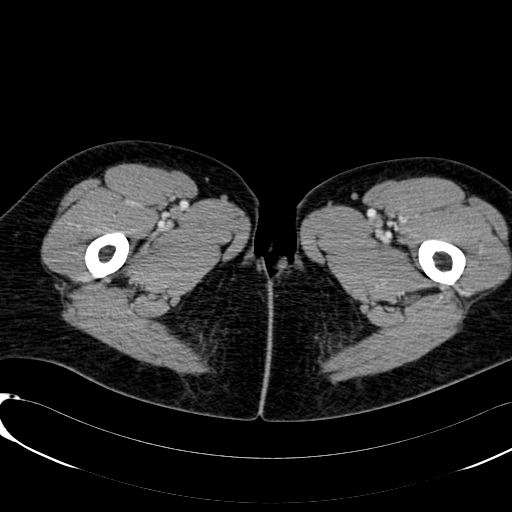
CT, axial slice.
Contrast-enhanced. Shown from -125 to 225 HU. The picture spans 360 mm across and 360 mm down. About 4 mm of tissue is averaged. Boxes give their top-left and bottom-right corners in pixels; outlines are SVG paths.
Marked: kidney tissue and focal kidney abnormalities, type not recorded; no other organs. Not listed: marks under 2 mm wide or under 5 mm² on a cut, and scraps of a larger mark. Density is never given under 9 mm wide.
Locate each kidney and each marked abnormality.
No kidney is on this slice, which lies roughly 25 cm below the level of the kidneys.